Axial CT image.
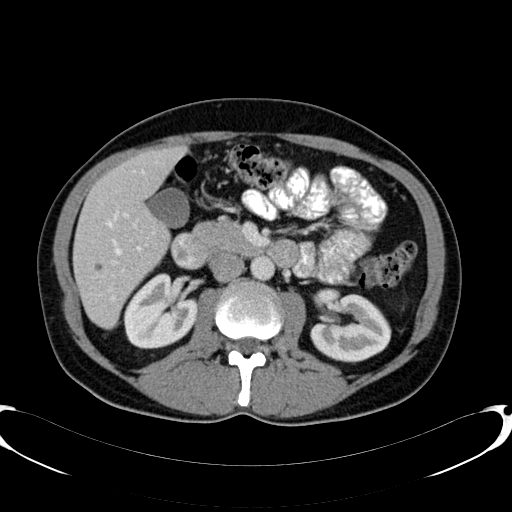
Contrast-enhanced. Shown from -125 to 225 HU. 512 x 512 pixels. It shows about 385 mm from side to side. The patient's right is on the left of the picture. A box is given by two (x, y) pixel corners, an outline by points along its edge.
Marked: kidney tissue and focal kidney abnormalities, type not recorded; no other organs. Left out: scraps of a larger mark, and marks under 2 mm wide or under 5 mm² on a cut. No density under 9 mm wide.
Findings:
Right kidney tissue: (123, 272)-(199, 350), at the level of its middle third. Left kidney tissue: in two parts, outline (348, 294) (361, 295) (362, 297) (373, 303) (372, 304) (382, 313) (391, 330) (390, 341) (384, 350) (377, 355) (370, 357) (367, 360) (359, 362) (344, 362) (342, 360) (336, 359) (325, 354) (316, 346) (311, 337) (313, 327) (319, 323) (333, 324) (337, 325) (340, 328) (346, 328) (347, 325) (348, 326) (350, 323) (353, 323) (355, 321) (355, 319) (352, 314) (341, 308) (343, 306) (340, 304) (340, 296) (342, 298) and outline (322, 290) (337, 290) (338, 293) (337, 300) (327, 306) (318, 306) (318, 300) (317, 299) (315, 300) (315, 298), cut through its middle third.
No focal abnormality is marked in either kidney on this image.